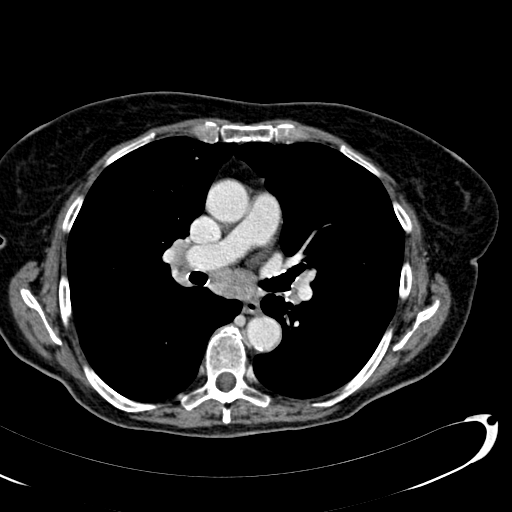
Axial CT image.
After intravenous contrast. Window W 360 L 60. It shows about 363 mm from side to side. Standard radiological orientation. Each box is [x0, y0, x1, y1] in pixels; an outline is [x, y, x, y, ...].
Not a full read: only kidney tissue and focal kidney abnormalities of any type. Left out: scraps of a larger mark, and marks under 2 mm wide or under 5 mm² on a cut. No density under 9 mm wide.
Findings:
No kidney is on this slice, which lies about 14 cm above the level of the kidneys.